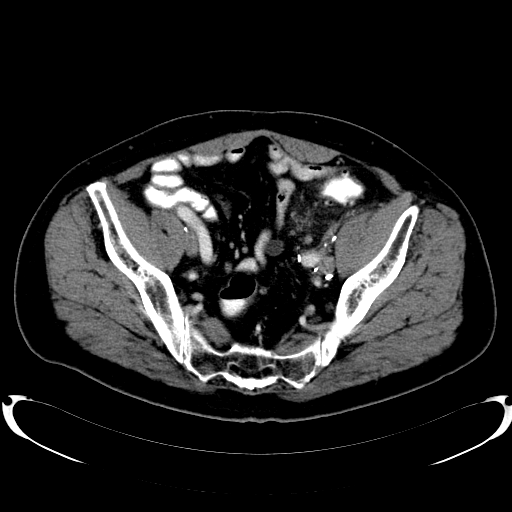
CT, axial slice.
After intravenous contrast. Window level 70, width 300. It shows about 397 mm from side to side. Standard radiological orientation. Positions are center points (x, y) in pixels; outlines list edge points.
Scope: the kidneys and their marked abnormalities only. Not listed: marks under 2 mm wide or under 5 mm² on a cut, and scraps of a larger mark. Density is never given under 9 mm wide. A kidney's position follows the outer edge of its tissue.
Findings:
No kidney is on this slice, which lies about 10 cm below the level of the kidneys.